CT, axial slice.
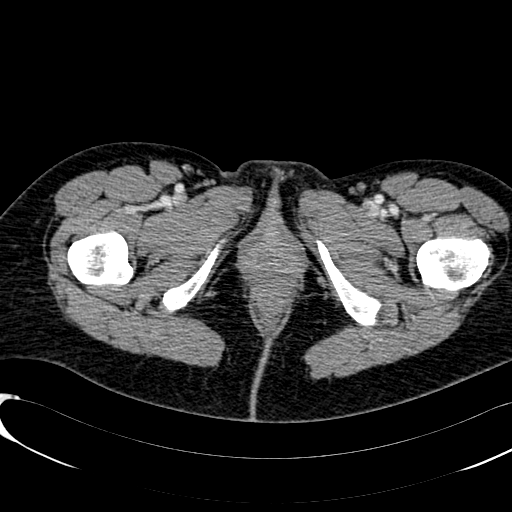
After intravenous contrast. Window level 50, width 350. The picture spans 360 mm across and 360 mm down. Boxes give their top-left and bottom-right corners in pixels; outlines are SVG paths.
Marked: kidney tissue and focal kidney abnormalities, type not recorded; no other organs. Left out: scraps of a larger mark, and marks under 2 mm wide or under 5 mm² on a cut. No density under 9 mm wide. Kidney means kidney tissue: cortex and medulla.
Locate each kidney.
This slice is roughly 21 cm below the level of the kidneys and shows no kidney.
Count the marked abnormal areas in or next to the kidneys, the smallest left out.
None.